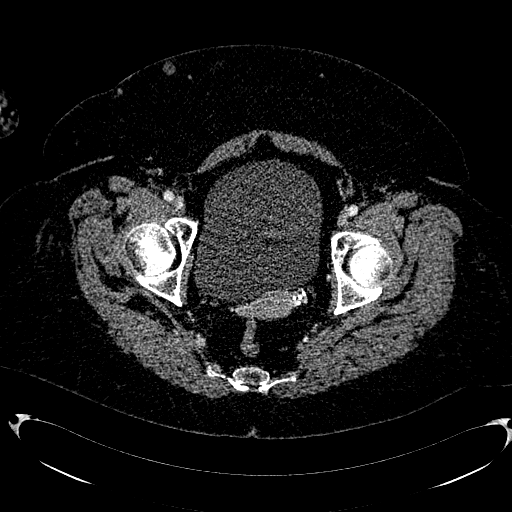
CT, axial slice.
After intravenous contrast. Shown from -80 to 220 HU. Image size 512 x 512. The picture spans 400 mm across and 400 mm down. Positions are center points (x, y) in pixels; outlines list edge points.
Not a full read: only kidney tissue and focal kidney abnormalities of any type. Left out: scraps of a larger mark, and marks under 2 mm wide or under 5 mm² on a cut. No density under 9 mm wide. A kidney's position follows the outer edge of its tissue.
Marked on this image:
No kidney is on this slice, which lies about 12 cm below the level of the kidneys.